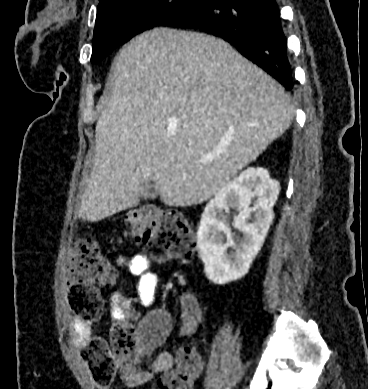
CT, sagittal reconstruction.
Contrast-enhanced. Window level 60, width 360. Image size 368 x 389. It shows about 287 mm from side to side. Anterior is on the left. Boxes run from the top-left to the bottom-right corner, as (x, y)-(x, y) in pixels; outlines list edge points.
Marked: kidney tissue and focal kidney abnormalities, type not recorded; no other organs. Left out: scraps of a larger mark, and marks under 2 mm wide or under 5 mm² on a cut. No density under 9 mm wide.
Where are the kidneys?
Right kidney (195, 165)-(281, 286).
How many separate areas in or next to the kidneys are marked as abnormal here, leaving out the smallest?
None.
No focal abnormality is recorded in the right kidney on this cut.